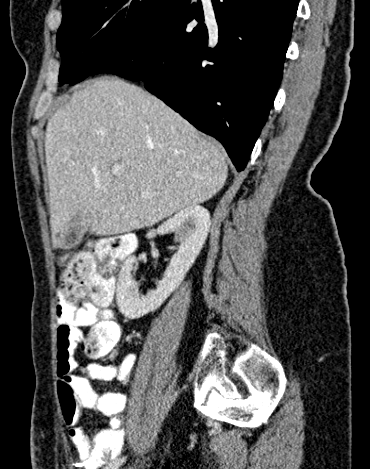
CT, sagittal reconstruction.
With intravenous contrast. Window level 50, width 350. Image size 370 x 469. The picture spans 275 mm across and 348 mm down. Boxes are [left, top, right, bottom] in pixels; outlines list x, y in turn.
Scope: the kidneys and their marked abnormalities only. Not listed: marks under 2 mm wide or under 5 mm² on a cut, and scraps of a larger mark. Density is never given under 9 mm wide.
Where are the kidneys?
The right renal parenchyma is at [114, 203, 213, 321].
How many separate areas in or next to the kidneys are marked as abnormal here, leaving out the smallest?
None.
The right kidney shows no marked abnormality here.